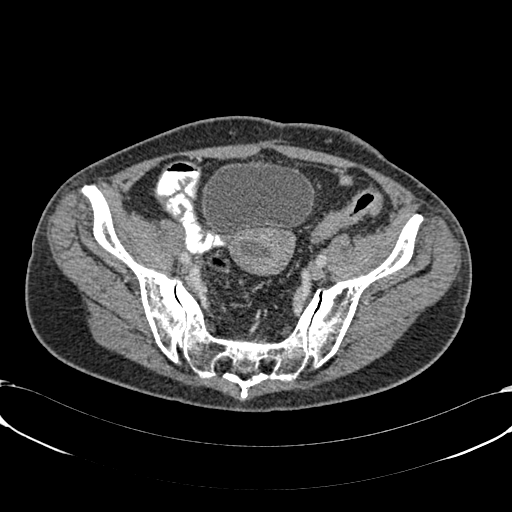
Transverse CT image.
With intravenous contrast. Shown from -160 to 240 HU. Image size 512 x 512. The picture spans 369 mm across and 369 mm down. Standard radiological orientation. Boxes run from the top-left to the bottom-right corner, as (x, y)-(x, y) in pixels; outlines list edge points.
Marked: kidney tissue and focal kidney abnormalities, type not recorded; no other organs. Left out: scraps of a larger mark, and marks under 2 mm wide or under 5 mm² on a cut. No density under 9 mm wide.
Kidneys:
No kidney is on this slice, which lies about 9 cm below the level of the kidneys.